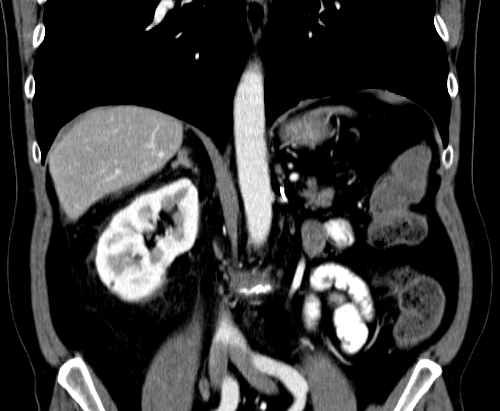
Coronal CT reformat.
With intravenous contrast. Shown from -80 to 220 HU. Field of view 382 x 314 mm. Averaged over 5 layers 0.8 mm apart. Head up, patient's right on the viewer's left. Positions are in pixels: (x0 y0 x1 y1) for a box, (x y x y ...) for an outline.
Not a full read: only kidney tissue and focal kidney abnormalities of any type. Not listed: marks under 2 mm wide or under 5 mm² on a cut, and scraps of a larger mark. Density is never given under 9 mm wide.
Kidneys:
Right kidney tissue: (93 176 201 303). The left kidney is absent.
Abnormality of the right kidney, at (109 280 116 288); smaller than 5 mm in this plane.